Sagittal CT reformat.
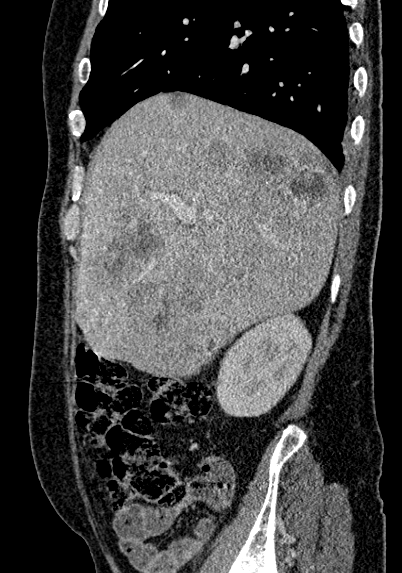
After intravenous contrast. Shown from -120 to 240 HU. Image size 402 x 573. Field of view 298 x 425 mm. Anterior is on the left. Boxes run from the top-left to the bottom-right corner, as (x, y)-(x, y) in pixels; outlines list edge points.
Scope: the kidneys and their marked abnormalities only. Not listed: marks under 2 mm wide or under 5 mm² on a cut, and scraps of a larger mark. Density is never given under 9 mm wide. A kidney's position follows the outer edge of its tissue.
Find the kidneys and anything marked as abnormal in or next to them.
Right kidney (216, 315)-(314, 418).
The right kidney shows no marked focal lesion here.